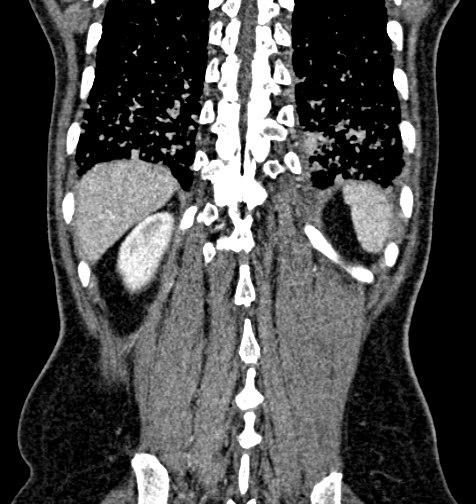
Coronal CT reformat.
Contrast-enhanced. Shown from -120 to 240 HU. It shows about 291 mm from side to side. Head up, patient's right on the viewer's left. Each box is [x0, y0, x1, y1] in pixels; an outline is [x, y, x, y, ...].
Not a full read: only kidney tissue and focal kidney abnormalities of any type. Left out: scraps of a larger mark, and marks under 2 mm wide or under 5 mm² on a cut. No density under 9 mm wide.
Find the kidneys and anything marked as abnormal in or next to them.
Right kidney tissue: outline [154, 214, 171, 214, 175, 217, 176, 221, 172, 232, 172, 243, 165, 252, 159, 264, 158, 272, 155, 276, 155, 279, 149, 284, 148, 288, 141, 291, 140, 295, 131, 297, 129, 295, 129, 292, 124, 287, 124, 284, 118, 279, 117, 268, 119, 263, 119, 252, 125, 239, 136, 225]. No left kidney on this image.
No focal abnormality is marked in the right kidney on this image.